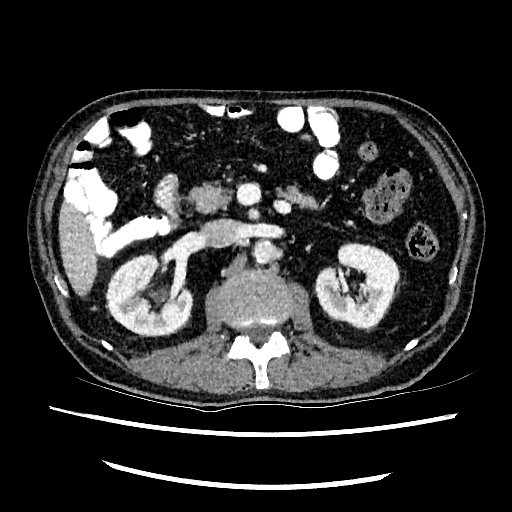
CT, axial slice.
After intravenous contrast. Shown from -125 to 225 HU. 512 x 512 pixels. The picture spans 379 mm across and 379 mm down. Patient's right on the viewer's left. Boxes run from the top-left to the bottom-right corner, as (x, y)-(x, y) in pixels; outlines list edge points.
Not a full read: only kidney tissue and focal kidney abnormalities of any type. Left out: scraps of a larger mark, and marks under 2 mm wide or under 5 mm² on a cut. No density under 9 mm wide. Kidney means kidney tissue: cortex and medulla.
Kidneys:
Right kidney tissue: (105, 253)-(194, 338). The left renal parenchyma is at (313, 241)-(401, 330).
No focal lesion is recorded in the left kidney on this cut.